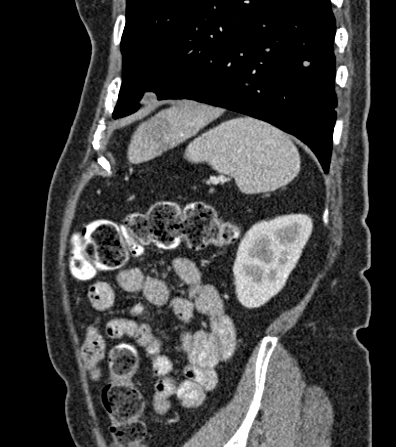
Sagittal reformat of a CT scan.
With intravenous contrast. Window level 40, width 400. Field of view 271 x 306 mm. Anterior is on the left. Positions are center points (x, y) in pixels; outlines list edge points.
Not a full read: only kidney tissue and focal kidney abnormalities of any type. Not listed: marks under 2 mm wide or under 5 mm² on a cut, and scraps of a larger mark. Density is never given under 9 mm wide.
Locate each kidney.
Left kidney tissue: outline (300, 213) (307, 214) (312, 218) (313, 230) (283, 288) (270, 300) (258, 308) (247, 307) (240, 300) (235, 290) (234, 264) (236, 261) (236, 250) (240, 242) (244, 236) (250, 231) (251, 227) (256, 223) (259, 223) (263, 220) (277, 218) (282, 215).
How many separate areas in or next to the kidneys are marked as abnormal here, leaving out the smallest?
None.
No abnormality is recorded in the left kidney on this cut.